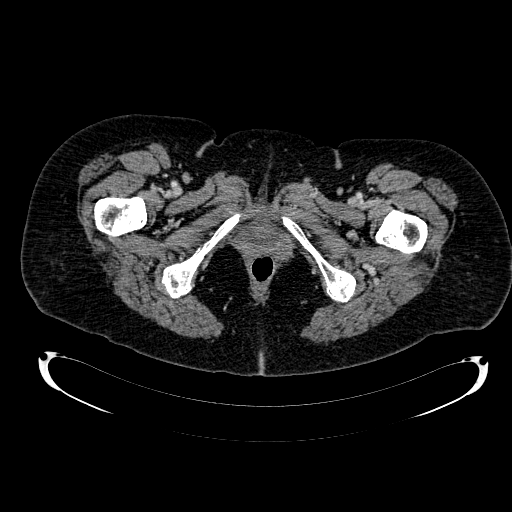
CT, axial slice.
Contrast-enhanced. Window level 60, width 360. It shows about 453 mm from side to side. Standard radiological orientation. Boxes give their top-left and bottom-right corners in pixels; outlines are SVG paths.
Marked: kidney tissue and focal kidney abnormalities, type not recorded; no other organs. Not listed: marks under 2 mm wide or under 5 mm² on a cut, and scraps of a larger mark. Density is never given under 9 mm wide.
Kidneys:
This slice is roughly 20 cm below the level of the kidneys and shows no kidney.